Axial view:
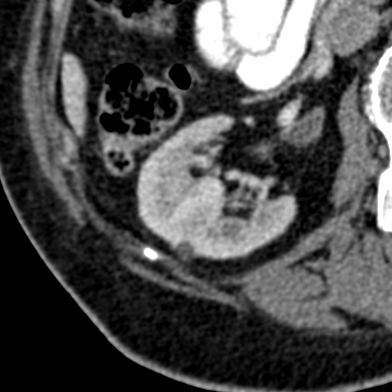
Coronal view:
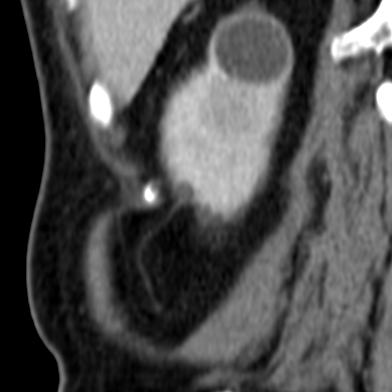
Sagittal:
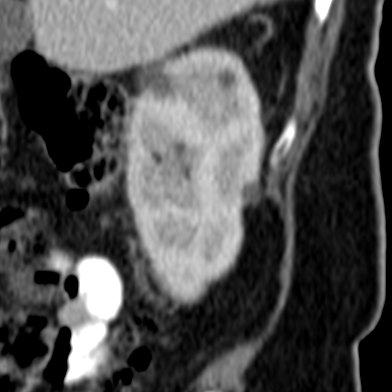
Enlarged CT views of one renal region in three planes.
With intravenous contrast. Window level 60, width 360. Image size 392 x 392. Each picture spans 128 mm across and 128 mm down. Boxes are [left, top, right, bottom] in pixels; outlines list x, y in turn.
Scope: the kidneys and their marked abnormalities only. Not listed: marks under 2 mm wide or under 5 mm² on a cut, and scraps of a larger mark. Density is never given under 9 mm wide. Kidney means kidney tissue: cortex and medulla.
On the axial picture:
Right kidney tissue: [134, 113, 299, 263], cut through its interpolar region.
| Finding | Site and notes | Size | Density | Location |
|---|---|---|---|---|
| focal abnormality, right kidney | posterior part | 7 x 6 mm | - | [173, 239, 196, 265] |
| focal abnormality, right kidney | posteromedial part | 7 x 6 mm | - | [221, 218, 241, 240] |
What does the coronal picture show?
Right kidney tissue: outline [211, 48, 216, 48, 220, 63, 233, 78, 261, 82, 272, 79, 284, 71, 288, 72, 288, 77, 269, 147, 267, 166, 255, 190, 237, 213, 227, 219, 215, 217, 208, 220, 207, 215, 210, 211, 206, 208, 196, 207, 194, 193, 191, 187, 186, 183, 179, 186, 173, 185, 164, 151, 164, 119, 174, 97, 185, 81, 201, 69, 208, 58].
| Finding | Site and notes | Size | Density | Location |
|---|---|---|---|---|
| focal abnormality, right kidney | lateral part | 8 x 7 mm | - | [172, 180, 197, 206] |
| focal abnormality, right kidney | smaller than 5 mm in this plane | - | - | [195, 205, 213, 220] |
| focal abnormality, right kidney | upper pole | 28 x 25 mm | - | [214, 4, 295, 85] |
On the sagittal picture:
Right kidney tissue: outline [201, 50, 223, 50, 235, 55, 240, 60, 252, 82, 257, 97, 263, 121, 264, 146, 259, 165, 259, 178, 257, 181, 247, 185, 242, 192, 244, 209, 241, 217, 241, 238, 232, 266, 197, 292, 196, 295, 198, 298, 183, 299, 179, 298, 177, 293, 170, 290, 158, 275, 146, 253, 138, 231, 130, 203, 127, 173, 128, 129, 134, 99, 143, 89, 150, 88, 160, 93, 165, 93, 171, 89, 172, 82, 162, 68, 163, 62].
| Finding | Site and notes | Size | Density | Location |
|---|---|---|---|---|
| focal abnormality, right kidney | anterior part | 13 x 10 mm | - | [135, 59, 175, 96] |
| focal abnormality, right kidney | upper pole | 5 x 5 mm | - | [218, 70, 236, 90] |
| focal abnormality, right kidney | posterior interpolar region | 8 x 7 mm | - | [240, 179, 264, 206] |
Axial [173, 239, 196, 265], coronal [172, 180, 197, 206] and sagittal [240, 179, 264, 206] show the same focal abnormality: right kidney, posterior interpolar region, transverse 7 mm, AP 7 mm, craniocaudal 7 mm.